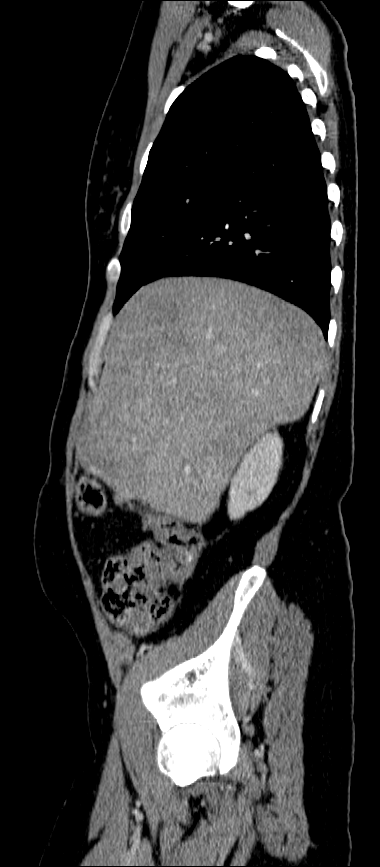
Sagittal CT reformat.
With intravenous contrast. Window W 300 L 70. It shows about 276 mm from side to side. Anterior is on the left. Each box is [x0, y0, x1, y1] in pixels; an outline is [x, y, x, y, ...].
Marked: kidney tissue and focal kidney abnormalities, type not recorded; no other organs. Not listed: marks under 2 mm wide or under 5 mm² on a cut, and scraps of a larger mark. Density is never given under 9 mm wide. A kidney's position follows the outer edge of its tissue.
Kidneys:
Right kidney tissue: outline [264, 434, 274, 434, 283, 444, 284, 458, 279, 466, 279, 478, 271, 493, 257, 510, 254, 510, 246, 516, 244, 516, 240, 522, 230, 522, 230, 520, 227, 518, 227, 514, 225, 511, 227, 498, 231, 492, 228, 483, 237, 467, 243, 461, 247, 450, 262, 440, 264, 438].
The right kidney shows no marked lesion here.